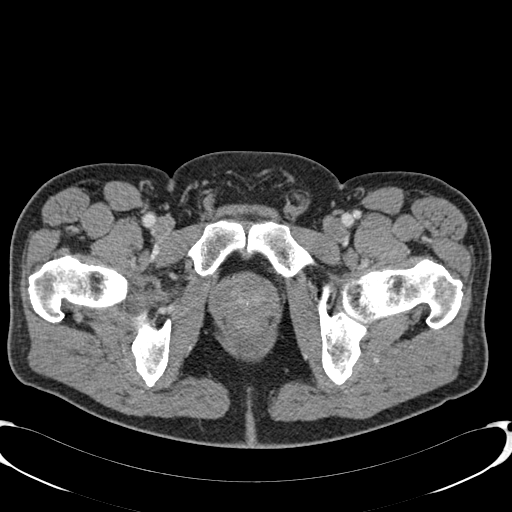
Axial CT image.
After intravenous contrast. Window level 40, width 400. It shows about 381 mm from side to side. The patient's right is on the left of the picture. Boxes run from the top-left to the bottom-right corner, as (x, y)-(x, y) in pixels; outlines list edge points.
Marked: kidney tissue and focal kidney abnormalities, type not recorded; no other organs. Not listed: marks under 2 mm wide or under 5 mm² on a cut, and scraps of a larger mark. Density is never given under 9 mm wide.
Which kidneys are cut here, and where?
The slice lies below the level of the kidneys, by about 23 cm; no kidney tissue is cut.
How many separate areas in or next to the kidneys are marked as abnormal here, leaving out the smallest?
None.